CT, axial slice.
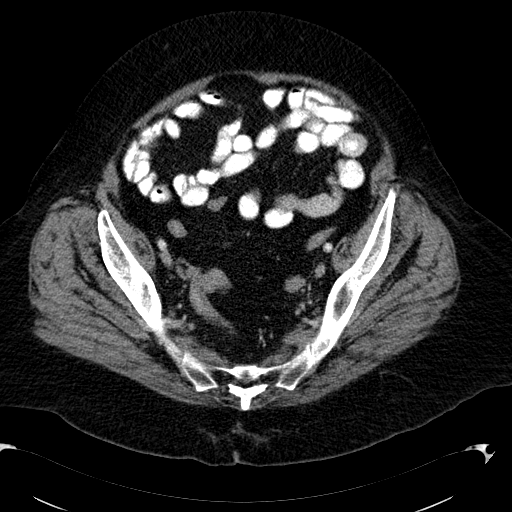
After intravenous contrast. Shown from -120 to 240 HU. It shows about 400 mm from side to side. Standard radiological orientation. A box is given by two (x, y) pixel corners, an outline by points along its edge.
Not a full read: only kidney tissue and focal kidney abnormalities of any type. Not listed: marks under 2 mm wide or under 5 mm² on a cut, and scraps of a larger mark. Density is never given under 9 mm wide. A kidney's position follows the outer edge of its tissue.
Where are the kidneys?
No kidney is on this slice, which lies roughly 12 cm below the level of the kidneys.
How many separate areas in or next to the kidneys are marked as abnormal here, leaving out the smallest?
None.